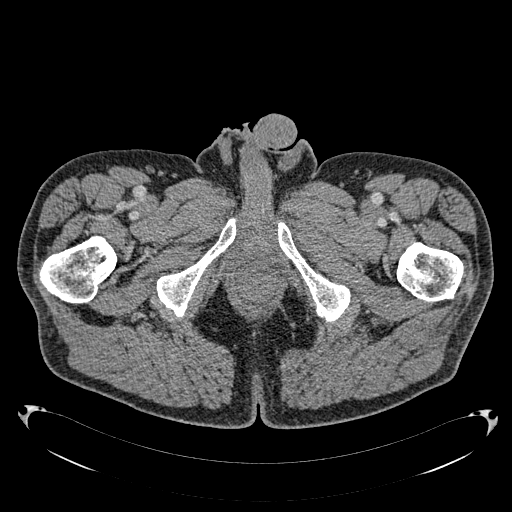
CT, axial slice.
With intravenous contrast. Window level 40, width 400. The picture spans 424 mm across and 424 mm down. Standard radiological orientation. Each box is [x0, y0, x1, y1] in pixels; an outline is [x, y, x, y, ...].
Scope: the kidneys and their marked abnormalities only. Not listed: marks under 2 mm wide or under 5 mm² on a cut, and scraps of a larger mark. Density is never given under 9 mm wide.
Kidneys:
No kidney is on this slice, which lies roughly 24 cm below the level of the kidney.